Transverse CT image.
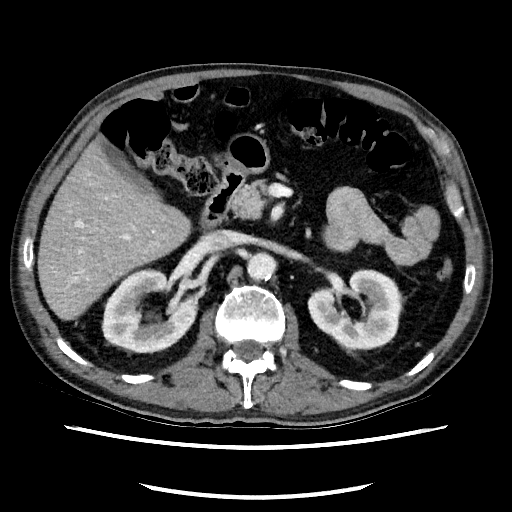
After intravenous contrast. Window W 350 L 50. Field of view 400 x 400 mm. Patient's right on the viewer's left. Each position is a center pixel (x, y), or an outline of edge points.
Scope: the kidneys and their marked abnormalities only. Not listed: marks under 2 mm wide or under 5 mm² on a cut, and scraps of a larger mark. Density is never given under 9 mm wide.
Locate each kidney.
Right kidney tissue: outline (143, 270) (160, 271) (162, 274) (165, 275) (166, 283) (165, 286) (161, 289) (157, 289) (156, 291) (152, 291) (142, 295) (136, 307) (136, 311) (138, 314) (140, 314) (140, 321) (138, 322) (139, 325) (146, 326) (150, 324) (162, 324) (169, 319) (169, 317) (172, 315) (174, 308) (175, 309) (180, 302) (185, 301) (189, 297) (195, 297) (197, 300) (197, 312) (195, 320) (186, 331) (186, 333) (172, 346) (159, 351) (137, 352) (131, 349) (125, 349) (118, 346) (117, 344) (111, 344) (106, 339) (104, 330) (102, 329) (102, 324) (104, 323) (106, 303) (108, 302) (109, 298) (113, 295) (116, 288) (128, 276), cut through its interpolar region. Left kidney tissue: outline (358, 270) (374, 270) (388, 276) (396, 283) (398, 290) (401, 293) (402, 310) (399, 313) (398, 328) (396, 335) (390, 342) (381, 347) (352, 349) (342, 346) (336, 339) (331, 335) (325, 333) (315, 324) (314, 320) (311, 317) (310, 311) (308, 310) (308, 300) (310, 299) (312, 293) (318, 291) (319, 289) (332, 289) (334, 296) (333, 304) (341, 315) (348, 317) (352, 323) (357, 323) (358, 321) (365, 320) (367, 316) (370, 314) (372, 303) (364, 293) (353, 293) (351, 289) (351, 284) (349, 283) (352, 274); the slice crosses its interpolar region.
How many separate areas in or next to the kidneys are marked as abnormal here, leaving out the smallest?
None to list on this cut.
The right kidney shows no marked abnormality here.